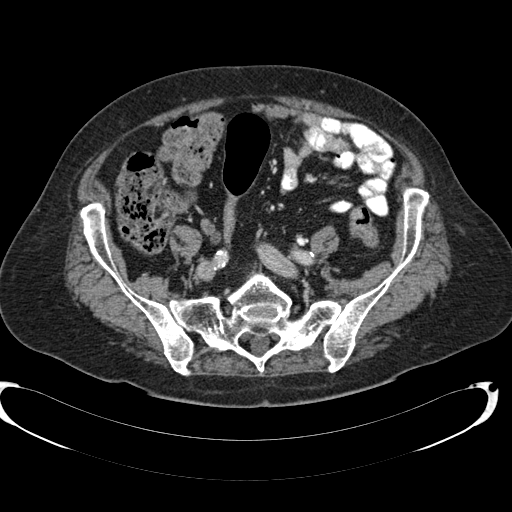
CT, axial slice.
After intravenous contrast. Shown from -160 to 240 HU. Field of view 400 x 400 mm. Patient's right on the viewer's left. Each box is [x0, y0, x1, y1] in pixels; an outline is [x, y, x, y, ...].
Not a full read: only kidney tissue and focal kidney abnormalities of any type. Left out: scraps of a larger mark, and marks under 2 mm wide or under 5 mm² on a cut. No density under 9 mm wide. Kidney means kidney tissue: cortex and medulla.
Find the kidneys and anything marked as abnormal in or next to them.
This slice is about 4 cm below the level of the kidneys and shows no kidney.